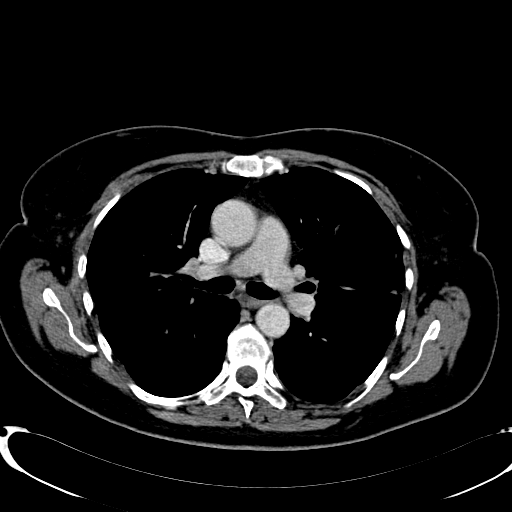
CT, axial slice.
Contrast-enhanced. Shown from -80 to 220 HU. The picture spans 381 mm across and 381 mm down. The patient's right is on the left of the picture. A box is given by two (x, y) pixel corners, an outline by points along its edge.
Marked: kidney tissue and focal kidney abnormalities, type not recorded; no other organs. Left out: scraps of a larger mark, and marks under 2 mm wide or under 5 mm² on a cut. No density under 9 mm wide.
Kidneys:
The slice lies above the level of the kidneys, by about 15 cm; no kidney tissue is cut.